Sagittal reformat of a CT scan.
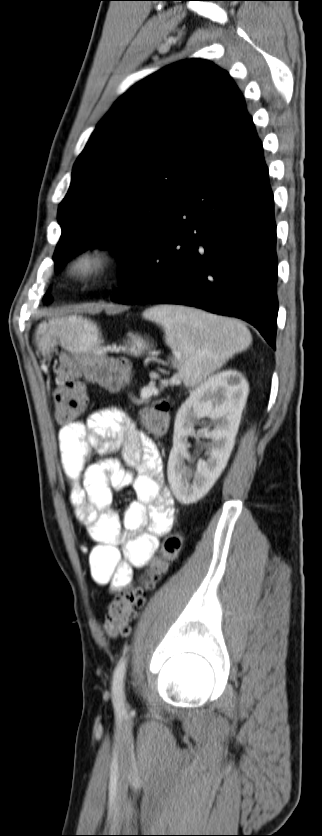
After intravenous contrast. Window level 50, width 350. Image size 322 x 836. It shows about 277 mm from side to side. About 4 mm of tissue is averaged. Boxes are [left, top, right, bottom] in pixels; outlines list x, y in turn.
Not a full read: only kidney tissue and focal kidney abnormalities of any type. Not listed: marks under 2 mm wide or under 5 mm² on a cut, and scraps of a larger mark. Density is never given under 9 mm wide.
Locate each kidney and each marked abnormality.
The left renal parenchyma is at [165, 367, 251, 507].